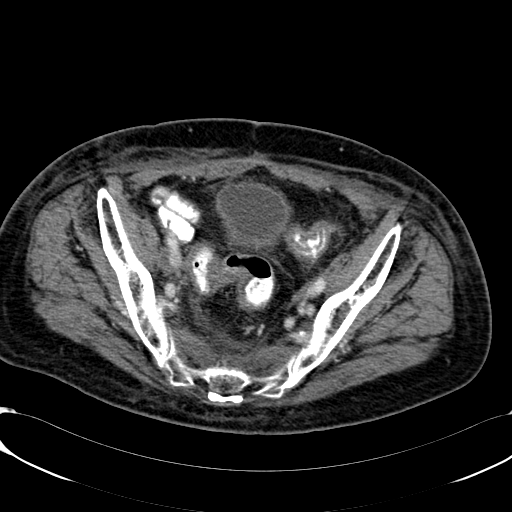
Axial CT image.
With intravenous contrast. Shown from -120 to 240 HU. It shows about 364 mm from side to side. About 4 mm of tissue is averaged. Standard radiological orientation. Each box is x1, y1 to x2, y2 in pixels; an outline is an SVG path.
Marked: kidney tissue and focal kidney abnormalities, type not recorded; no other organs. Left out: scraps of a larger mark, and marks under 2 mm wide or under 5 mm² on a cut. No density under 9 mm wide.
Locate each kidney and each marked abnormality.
The slice lies below the level of the kidneys, by roughly 9 cm; no kidney tissue is cut.